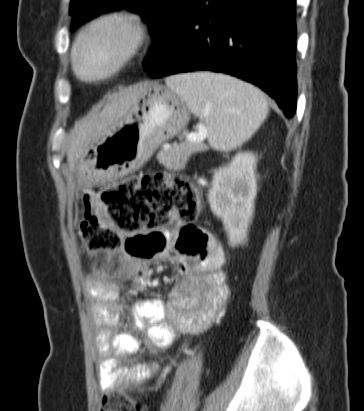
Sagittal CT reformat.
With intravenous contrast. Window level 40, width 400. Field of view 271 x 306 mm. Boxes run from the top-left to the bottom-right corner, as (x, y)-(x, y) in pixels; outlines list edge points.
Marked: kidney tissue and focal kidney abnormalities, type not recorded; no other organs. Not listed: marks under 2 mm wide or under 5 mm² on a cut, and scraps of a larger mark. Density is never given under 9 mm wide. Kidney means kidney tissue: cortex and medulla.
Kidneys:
Left kidney tissue: outline (246, 151) (255, 153) (257, 156) (257, 194) (255, 201) (255, 209) (253, 212) (252, 221) (248, 229) (248, 236) (246, 242) (241, 246) (230, 246) (228, 242) (228, 237) (226, 235) (222, 223) (210, 209) (208, 201) (208, 190) (212, 184) (214, 172) (219, 167) (225, 165) (230, 161) (237, 153) (243, 153).
No focal abnormality is marked in the left kidney on this image.